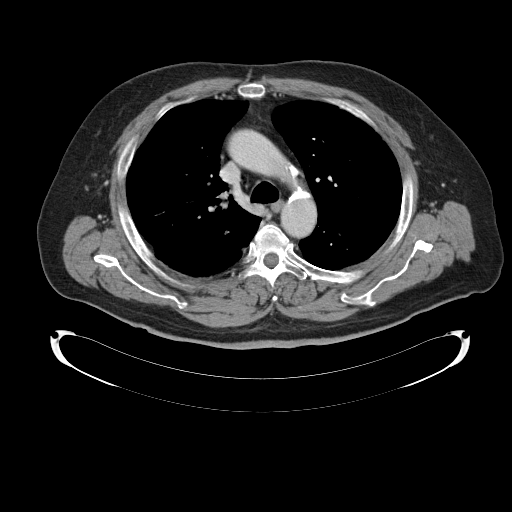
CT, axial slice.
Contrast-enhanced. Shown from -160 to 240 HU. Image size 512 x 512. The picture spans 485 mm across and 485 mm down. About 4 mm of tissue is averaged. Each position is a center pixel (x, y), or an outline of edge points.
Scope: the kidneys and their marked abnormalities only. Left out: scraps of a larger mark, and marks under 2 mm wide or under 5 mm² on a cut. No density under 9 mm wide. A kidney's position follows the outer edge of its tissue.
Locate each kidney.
The slice lies above the level of the kidneys, by roughly 19 cm; no kidney tissue is cut.
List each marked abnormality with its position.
None.